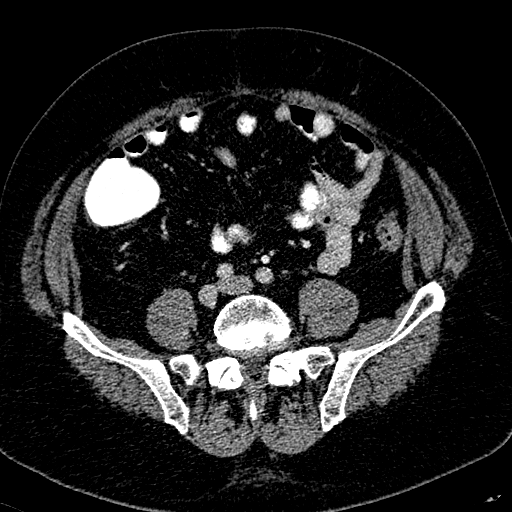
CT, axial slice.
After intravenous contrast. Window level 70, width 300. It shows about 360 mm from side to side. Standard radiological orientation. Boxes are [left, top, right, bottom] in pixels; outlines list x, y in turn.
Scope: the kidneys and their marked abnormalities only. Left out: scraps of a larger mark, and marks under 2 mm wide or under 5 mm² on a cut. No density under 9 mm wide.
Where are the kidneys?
No kidney is on this slice, which lies about 5 cm below the level of the kidneys.
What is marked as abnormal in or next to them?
None.